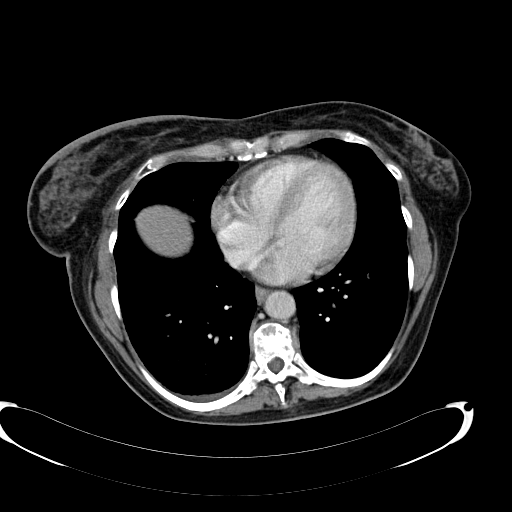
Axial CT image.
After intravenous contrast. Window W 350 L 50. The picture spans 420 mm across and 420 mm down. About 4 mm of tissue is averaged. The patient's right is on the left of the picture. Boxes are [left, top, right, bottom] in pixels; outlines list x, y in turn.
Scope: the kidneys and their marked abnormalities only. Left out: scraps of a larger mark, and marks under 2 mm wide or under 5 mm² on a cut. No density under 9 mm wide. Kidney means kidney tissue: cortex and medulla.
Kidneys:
The slice lies above the level of the kidneys, by about 8 cm; no kidney tissue is cut.